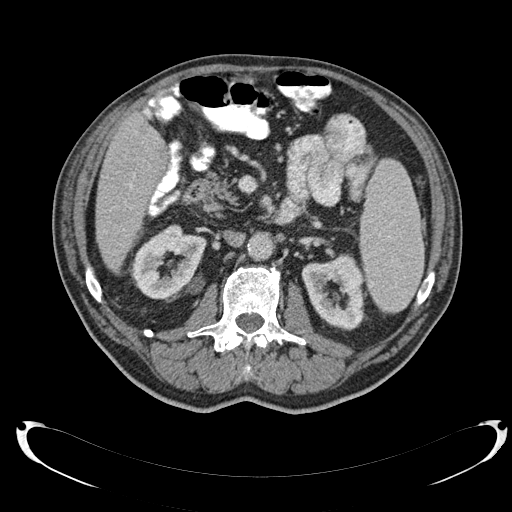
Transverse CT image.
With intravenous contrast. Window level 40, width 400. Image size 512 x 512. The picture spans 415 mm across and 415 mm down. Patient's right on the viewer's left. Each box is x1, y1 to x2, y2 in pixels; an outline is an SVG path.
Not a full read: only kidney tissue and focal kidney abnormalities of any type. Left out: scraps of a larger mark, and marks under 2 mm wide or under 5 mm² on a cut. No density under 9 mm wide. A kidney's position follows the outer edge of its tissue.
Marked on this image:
Right kidney tissue: outline M172 226H177L182 231L186 239L192 236L199 237L206 241V246L204 249L202 259L195 273L177 292L166 297H152L145 294L137 286L134 275L135 261L141 249L152 237Z. Left kidney tissue: outline M341 255H349L350 257H352L361 273L360 288L361 293L363 294V320L354 329L339 328L332 326L331 324L324 321L318 315L315 308L313 307L310 297L308 296L305 282L302 278V270L306 265L311 263L323 264L332 262Z.
The right kidney has a focal lesion of 17 x 12 mm, posteromedial part, at x1=186 y1=275 x2=206 y2=296; attenuation near 15 HU, near water density.
No focal abnormality is marked in the left kidney on this image.